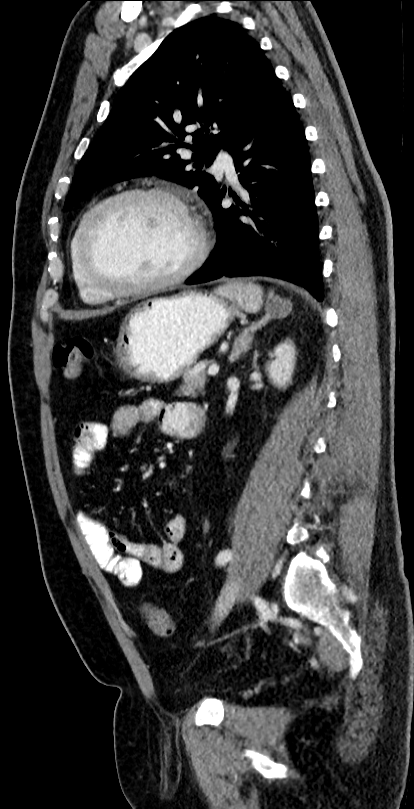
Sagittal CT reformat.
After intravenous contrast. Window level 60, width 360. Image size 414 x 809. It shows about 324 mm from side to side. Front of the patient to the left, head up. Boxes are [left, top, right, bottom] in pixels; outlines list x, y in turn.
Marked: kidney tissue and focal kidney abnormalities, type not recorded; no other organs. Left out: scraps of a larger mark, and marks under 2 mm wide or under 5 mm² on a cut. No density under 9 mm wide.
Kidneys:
Left kidney [267, 341, 296, 387].
The left kidney shows no marked lesion here.